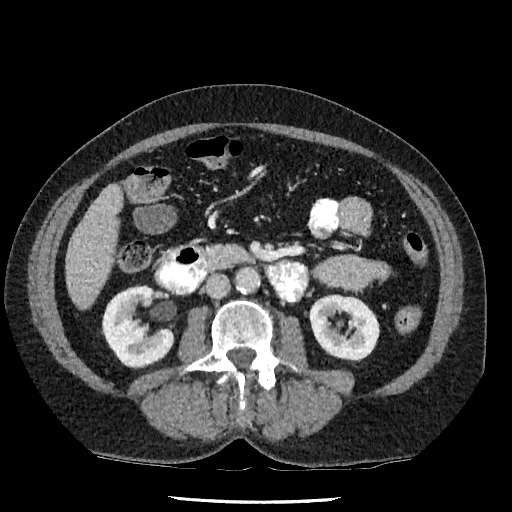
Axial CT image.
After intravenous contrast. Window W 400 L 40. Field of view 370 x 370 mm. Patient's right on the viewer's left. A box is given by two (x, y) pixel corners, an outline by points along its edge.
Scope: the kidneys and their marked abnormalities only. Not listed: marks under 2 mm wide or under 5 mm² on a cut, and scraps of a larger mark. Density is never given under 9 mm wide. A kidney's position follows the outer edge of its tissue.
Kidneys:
Right kidney tissue: (101, 285)-(174, 369); the slice crosses its middle third. The left renal parenchyma is at (308, 293)-(381, 361), cut through its lower third.
No lesion is recorded in either kidney on this cut.